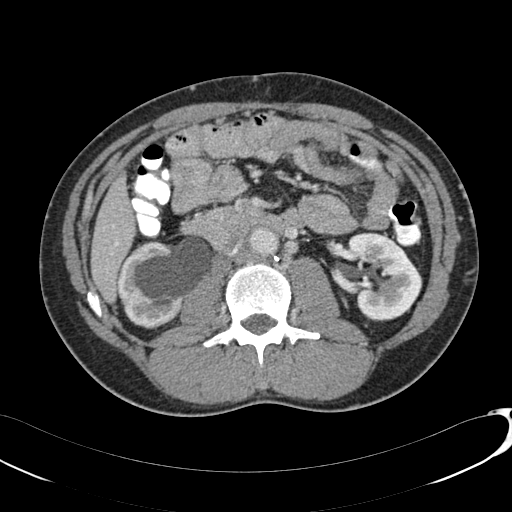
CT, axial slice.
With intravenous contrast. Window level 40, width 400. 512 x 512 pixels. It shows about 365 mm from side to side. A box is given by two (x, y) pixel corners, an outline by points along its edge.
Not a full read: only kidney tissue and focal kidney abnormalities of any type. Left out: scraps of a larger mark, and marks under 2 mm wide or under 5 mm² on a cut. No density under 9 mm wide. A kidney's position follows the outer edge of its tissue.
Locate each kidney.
Right kidney (116, 241)-(183, 329); the slice crosses its middle third. Left kidney tissue: (347, 231)-(424, 322); the slice crosses its middle third.
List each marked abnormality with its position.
No focal abnormality is marked in either kidney on this image.